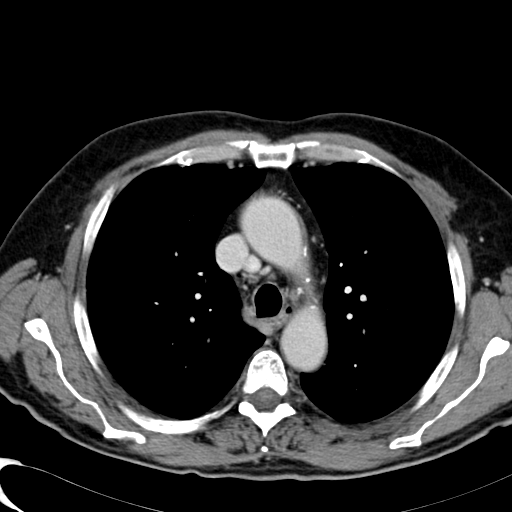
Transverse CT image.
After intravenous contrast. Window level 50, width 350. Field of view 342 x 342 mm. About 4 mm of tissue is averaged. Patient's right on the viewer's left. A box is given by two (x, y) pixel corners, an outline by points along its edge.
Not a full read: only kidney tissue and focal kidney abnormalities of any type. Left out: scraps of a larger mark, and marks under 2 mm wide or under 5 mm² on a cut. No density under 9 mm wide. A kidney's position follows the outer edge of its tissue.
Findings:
The slice lies above the level of the kidneys, by roughly 19 cm; no kidney tissue is cut.